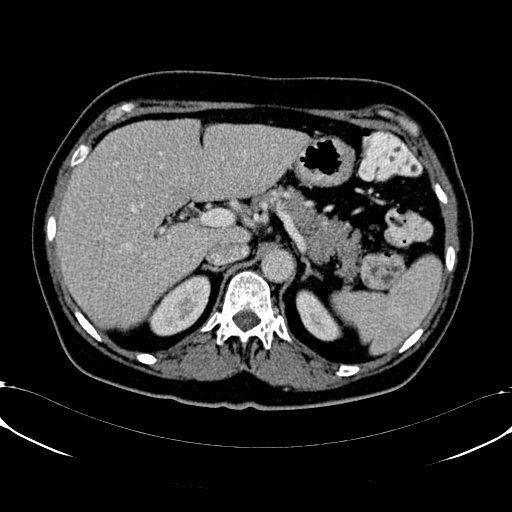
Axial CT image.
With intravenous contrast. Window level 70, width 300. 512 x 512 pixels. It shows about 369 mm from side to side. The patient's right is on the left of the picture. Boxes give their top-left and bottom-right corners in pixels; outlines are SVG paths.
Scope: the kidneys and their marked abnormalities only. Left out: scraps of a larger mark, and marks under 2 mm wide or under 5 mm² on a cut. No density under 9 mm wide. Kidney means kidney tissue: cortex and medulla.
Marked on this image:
The right renal parenchyma is at x1=148 y1=274 x2=212 y2=337, at the level of its upper pole. The left renal parenchyma is at x1=293 y1=288 x2=343 y2=344, at the level of its upper pole.
No focal abnormality is marked in either kidney on this image.